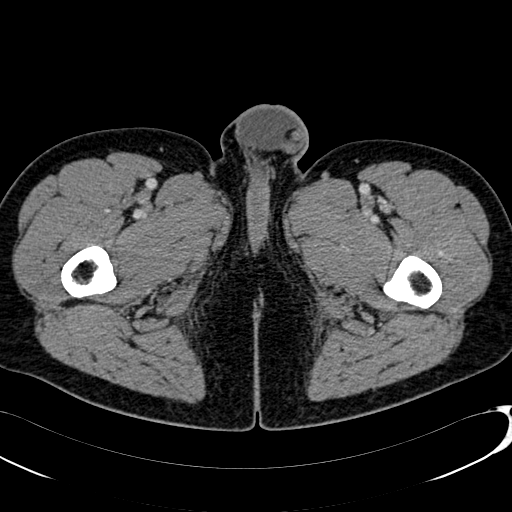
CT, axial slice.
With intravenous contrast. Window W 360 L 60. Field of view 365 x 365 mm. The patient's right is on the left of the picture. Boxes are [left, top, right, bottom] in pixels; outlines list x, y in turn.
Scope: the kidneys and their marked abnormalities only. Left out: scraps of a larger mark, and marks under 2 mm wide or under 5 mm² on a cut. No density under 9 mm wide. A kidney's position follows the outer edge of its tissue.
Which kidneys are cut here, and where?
This slice is roughly 27 cm below the level of the kidneys and shows no kidney.
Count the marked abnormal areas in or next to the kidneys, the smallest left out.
None.